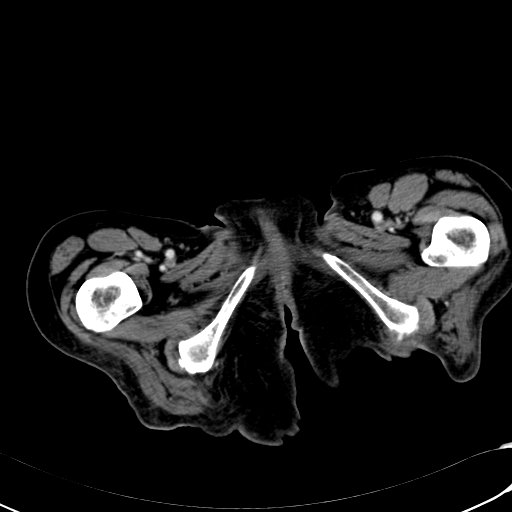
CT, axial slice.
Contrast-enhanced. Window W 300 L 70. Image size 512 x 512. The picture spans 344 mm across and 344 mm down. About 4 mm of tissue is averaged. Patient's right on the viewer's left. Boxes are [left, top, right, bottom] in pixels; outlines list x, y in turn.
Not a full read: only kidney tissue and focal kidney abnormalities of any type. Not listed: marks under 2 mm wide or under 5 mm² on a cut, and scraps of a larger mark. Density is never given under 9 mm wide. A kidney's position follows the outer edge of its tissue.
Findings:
This slice is roughly 22 cm below the level of the kidneys and shows no kidney.